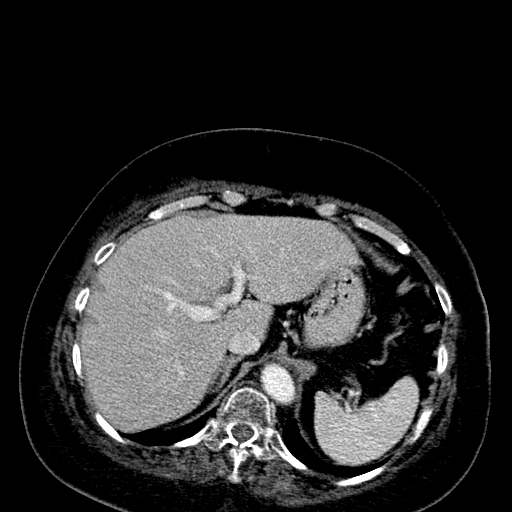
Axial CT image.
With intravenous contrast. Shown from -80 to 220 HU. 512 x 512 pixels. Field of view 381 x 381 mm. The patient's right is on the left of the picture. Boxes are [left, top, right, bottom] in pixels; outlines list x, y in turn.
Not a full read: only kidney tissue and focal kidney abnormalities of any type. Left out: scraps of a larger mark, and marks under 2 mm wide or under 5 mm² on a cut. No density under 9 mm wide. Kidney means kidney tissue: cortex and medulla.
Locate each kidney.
The slice lies above the level of the kidneys, by less than 3 cm; no kidney tissue is cut.
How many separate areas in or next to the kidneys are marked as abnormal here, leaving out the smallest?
None.